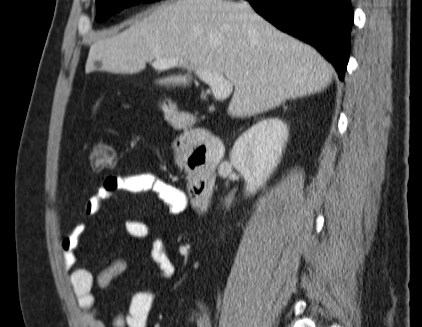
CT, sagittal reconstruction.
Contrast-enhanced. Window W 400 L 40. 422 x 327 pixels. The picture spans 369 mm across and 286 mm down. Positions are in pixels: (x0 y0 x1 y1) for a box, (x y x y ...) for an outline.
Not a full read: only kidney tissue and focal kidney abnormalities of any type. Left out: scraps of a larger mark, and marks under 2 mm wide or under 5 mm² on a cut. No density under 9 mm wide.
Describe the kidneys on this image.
Right kidney (229 115 289 196).
The right kidney shows no marked abnormality here.